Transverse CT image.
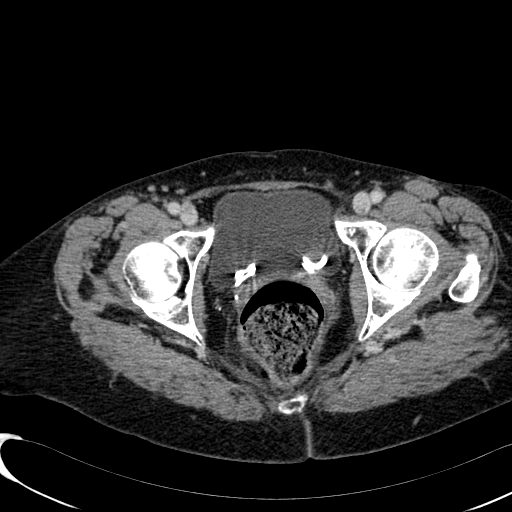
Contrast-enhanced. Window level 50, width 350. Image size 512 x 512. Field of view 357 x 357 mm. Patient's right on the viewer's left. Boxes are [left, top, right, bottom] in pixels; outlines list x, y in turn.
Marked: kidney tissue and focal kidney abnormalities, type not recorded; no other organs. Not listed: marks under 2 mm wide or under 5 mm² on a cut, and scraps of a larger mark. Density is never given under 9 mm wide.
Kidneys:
No kidney is on this slice, which lies roughly 16 cm below the level of the kidneys.